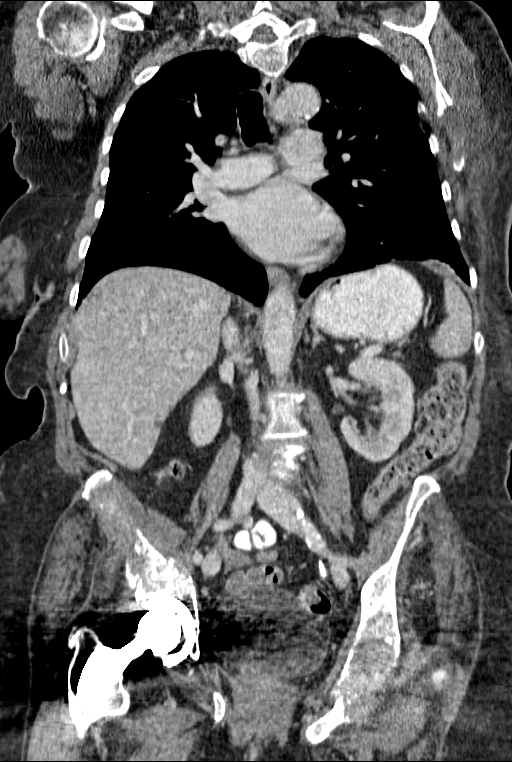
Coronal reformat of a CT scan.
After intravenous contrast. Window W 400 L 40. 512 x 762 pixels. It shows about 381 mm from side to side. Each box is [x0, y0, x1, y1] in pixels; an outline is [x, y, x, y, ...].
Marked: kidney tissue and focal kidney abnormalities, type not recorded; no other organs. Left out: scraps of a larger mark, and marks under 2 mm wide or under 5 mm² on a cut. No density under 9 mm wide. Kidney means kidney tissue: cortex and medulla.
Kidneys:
Right kidney tissue: [187, 387, 224, 447]. Left kidney [339, 357, 416, 464].
No focal abnormality is marked in either kidney on this image.